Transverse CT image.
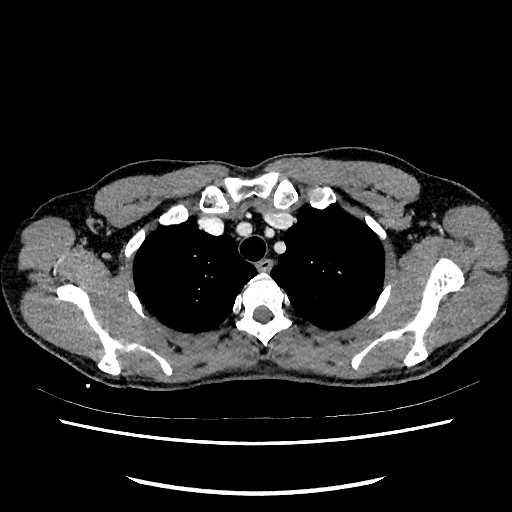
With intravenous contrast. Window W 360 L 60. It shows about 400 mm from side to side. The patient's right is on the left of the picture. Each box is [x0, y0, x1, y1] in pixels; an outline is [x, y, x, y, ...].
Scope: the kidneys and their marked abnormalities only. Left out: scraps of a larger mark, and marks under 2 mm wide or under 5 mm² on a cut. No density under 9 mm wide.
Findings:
No kidney is on this slice, which lies about 25 cm above the level of the kidneys.